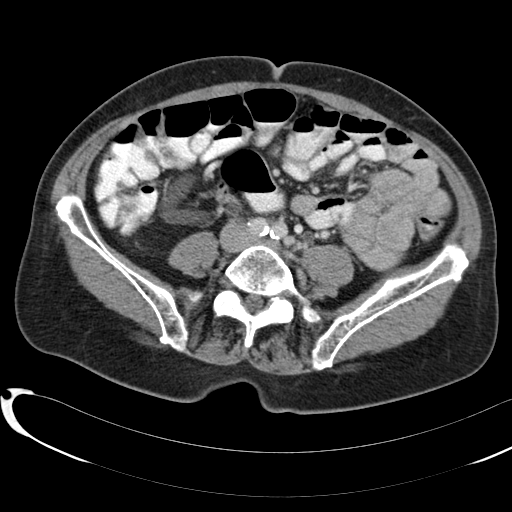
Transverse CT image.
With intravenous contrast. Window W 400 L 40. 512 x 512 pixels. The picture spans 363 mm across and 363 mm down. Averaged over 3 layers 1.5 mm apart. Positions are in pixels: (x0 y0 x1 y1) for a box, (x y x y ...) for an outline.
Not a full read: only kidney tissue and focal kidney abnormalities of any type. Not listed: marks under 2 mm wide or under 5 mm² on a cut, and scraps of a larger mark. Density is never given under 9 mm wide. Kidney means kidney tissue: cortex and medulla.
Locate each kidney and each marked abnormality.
No kidney is on this slice, which lies less than 3 cm below the level of the kidneys.